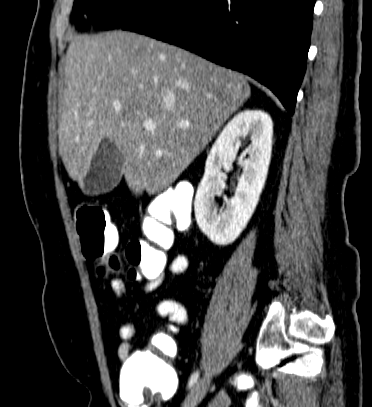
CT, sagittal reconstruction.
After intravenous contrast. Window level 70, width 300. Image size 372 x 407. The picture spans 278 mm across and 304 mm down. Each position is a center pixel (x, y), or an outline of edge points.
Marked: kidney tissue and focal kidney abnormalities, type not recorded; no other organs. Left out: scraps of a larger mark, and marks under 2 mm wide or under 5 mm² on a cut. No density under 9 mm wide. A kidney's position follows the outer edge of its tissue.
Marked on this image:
Right kidney tissue: outline (241, 110) (263, 110) (272, 118) (273, 144) (270, 153) (269, 170) (257, 207) (251, 216) (245, 230) (236, 241) (228, 245) (216, 245) (212, 243) (198, 227) (194, 212) (196, 191) (200, 180) (203, 177) (202, 175) (206, 169) (206, 159) (210, 148) (226, 124).
No abnormality is recorded in the right kidney on this cut.